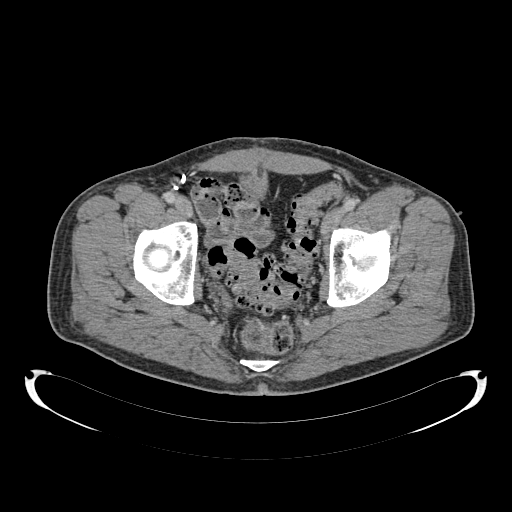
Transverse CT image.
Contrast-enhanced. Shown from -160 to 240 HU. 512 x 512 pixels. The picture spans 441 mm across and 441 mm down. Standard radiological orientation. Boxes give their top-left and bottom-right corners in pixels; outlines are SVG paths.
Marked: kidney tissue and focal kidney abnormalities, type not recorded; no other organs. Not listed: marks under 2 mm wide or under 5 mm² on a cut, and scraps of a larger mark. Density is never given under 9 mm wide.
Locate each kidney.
No kidney is on this slice, which lies about 13 cm below the level of the kidneys.
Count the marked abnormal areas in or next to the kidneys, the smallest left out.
None.